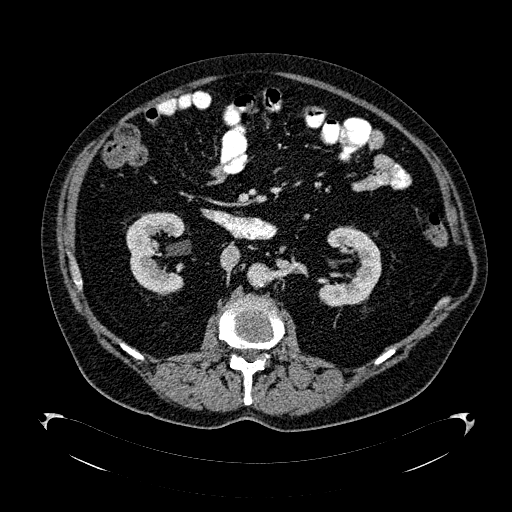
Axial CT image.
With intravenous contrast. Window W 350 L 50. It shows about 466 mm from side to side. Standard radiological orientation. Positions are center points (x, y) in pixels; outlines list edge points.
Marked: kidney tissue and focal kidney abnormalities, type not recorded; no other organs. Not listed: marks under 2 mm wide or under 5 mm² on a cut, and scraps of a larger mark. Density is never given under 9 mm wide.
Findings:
Right kidney tissue: outline (149, 213) (172, 213) (181, 218) (183, 221) (185, 231) (179, 237) (172, 237) (165, 231) (159, 231) (149, 238) (149, 242) (154, 247) (154, 256) (151, 259) (154, 262) (158, 263) (160, 270) (165, 273) (176, 273) (182, 276) (184, 285) (183, 288) (179, 291) (168, 294) (153, 293) (137, 282) (131, 270) (131, 251) (127, 247) (127, 233) (130, 226) (135, 221). Left kidney tissue: outline (339, 228) (356, 228) (367, 234) (373, 240) (380, 252) (382, 268) (378, 283) (374, 291) (369, 296) (356, 305) (336, 307) (328, 306) (323, 302) (323, 299) (320, 299) (320, 289) (324, 285) (348, 285) (356, 276) (361, 267) (360, 256) (353, 247) (330, 247) (327, 243) (328, 235) (332, 231).
No focal abnormality is marked in the right kidney on this image.